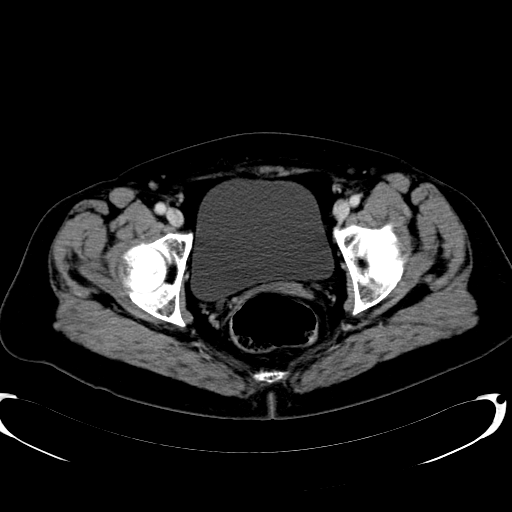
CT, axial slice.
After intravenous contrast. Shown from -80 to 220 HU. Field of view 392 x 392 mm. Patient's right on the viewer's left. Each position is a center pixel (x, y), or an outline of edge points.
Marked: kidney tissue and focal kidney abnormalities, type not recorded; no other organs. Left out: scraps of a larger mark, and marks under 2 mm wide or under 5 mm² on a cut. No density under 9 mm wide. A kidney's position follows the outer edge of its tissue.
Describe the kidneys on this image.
No kidney is on this slice, which lies roughly 15 cm below the level of the kidneys.